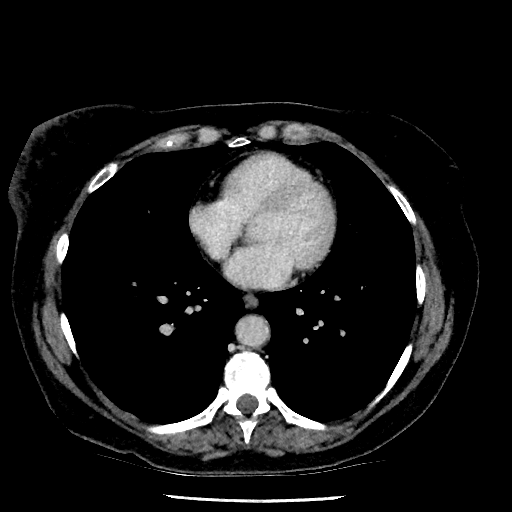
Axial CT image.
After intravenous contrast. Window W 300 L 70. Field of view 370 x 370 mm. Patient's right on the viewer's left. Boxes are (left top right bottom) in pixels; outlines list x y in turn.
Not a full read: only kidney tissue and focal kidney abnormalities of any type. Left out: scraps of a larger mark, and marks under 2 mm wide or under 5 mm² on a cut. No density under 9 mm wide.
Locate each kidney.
This slice is about 10 cm above the level of the kidneys and shows no kidney.
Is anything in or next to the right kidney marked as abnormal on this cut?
No.
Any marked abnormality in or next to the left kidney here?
No.